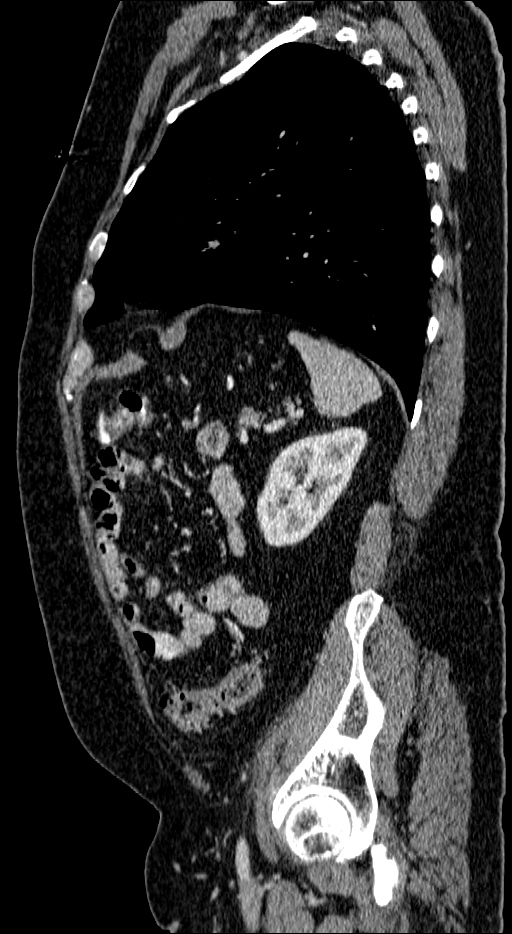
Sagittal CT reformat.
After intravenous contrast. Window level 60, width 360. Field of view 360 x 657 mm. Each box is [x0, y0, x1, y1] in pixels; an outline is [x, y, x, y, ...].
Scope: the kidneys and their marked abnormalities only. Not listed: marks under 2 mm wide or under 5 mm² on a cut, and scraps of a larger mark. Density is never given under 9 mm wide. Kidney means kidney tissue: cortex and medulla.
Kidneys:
Left kidney tissue: outline [337, 429, 363, 429, 366, 434, 366, 445, 356, 464, 356, 467, 353, 470, 353, 473, 346, 488, 333, 504, 326, 516, 317, 524, 315, 529, 307, 537, 292, 546, 282, 546, 280, 548, 271, 546, 260, 527, 259, 518, 257, 516, 257, 502, 265, 487, 274, 459, 287, 446, 290, 446, 293, 442, 296, 442, 303, 437, 309, 437, 311, 435, 322, 435, 324, 433, 332, 433].